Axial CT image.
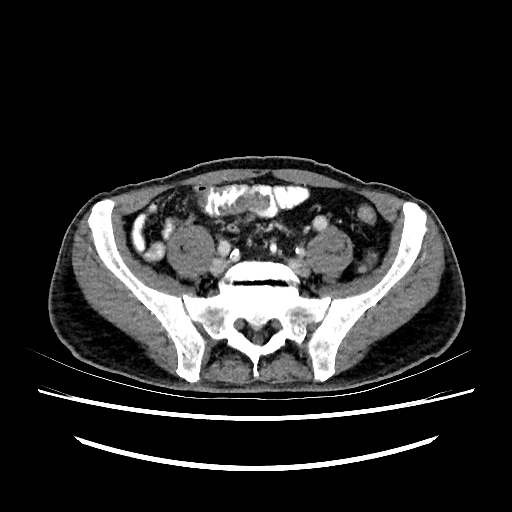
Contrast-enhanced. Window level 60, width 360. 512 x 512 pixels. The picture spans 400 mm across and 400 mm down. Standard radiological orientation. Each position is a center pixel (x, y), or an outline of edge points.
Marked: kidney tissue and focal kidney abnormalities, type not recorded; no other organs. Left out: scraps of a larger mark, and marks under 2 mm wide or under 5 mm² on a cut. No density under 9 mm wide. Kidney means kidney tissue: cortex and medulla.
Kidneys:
This slice is about 7 cm below the level of the kidneys and shows no kidney.